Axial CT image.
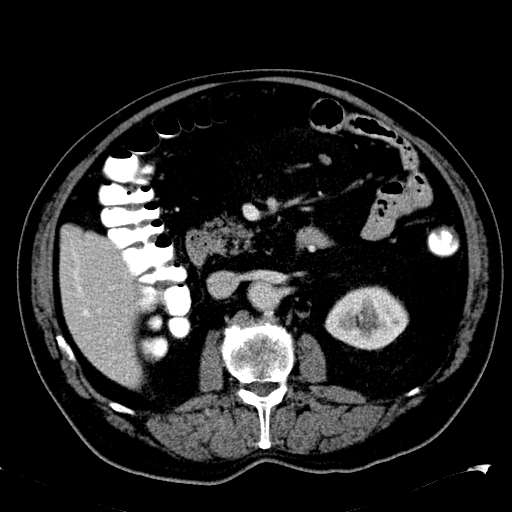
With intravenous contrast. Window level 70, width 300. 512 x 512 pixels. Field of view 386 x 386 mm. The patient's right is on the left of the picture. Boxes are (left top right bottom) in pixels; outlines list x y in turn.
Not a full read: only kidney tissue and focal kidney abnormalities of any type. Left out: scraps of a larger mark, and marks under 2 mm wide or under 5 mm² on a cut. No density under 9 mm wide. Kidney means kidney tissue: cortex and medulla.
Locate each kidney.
The right kidney is absent. Left kidney tissue: outline (374 287 386 289 392 296 397 298 401 302 403 308 406 310 407 319 409 321 407 322 406 328 403 330 403 332 385 348 371 350 355 348 354 346 346 344 345 342 338 340 337 338 332 336 326 329 326 318 328 317 330 310 334 307 334 305 342 297 344 297 346 294 350 292 353 292 354 290), at the level of its upper third.
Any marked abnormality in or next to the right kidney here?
No.
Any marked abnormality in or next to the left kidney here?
No. The left kidney shows no marked abnormality here.